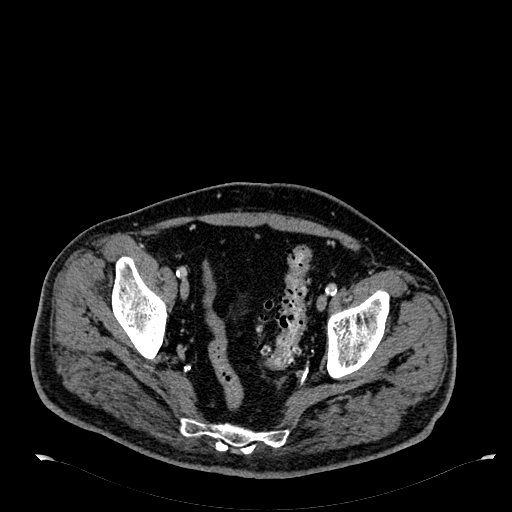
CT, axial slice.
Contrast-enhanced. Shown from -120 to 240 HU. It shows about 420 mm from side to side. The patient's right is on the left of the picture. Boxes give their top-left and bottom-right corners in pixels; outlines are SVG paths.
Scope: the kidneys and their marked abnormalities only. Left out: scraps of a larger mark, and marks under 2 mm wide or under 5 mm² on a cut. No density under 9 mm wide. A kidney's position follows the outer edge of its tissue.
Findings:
The slice lies below the level of the kidneys, by about 15 cm; no kidney tissue is cut.